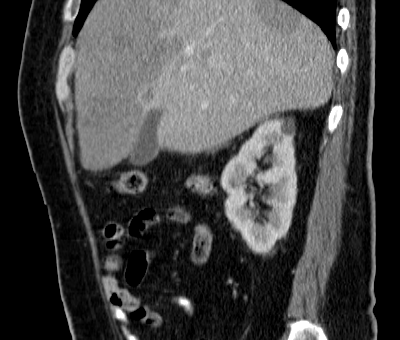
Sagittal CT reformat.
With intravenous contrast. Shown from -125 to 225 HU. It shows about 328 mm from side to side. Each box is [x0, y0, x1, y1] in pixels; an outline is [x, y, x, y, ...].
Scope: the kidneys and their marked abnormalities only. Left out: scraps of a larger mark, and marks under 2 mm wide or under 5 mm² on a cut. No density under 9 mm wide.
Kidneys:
Right kidney tissue: outline [274, 119, 285, 119, 281, 126, 281, 130, 285, 135, 292, 137, 292, 142, 289, 145, 289, 146, 295, 150, 297, 195, 295, 205, 292, 210, 290, 229, 286, 235, 275, 244, 269, 254, 255, 254, 247, 246, 241, 234, 231, 224, 226, 215, 225, 203, 228, 198, 228, 195, 221, 184, 221, 176, 231, 159, 240, 151, 256, 130, 264, 123].
Right renal focal lesion, at [230, 182, 236, 189]; under 5 mm on this cut. Focal lesion of the right kidney, posterior upper third, 17 x 14 mm, at [280, 116, 297, 138]; mean about 10 HU, close to water in density, darker than the nearby kidney tissue (about 110 HU). Focal lesion of the right kidney, posterior upper third, 6 x 4 mm, at [288, 142, 296, 149].
Summary: three marked focal lesions.